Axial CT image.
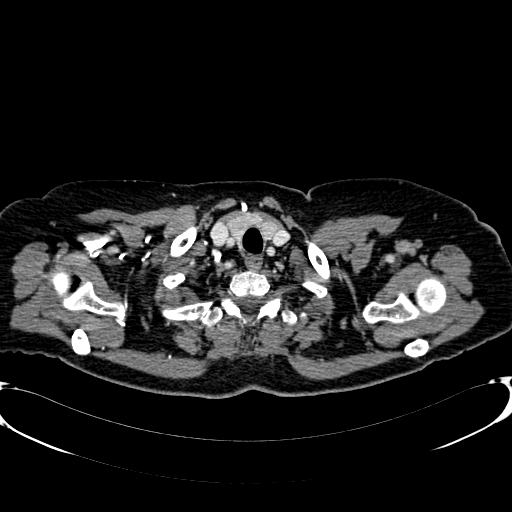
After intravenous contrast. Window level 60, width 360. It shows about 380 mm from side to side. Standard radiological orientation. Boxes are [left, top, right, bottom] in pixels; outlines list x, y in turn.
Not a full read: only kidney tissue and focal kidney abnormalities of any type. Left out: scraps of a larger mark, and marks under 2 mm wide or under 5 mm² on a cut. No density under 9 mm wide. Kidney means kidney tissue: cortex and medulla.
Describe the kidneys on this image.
The slice lies above the level of the kidney, by roughly 26 cm; no kidney tissue is cut.